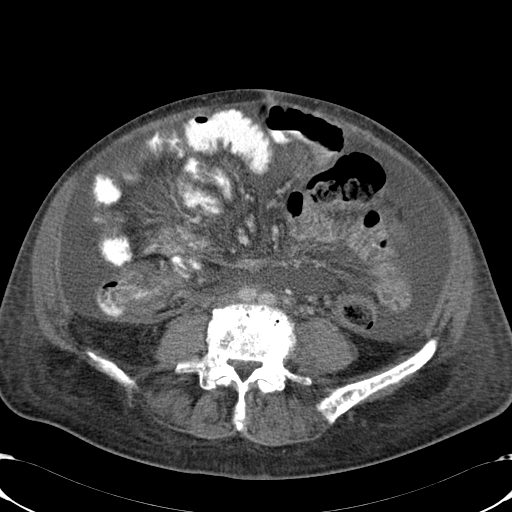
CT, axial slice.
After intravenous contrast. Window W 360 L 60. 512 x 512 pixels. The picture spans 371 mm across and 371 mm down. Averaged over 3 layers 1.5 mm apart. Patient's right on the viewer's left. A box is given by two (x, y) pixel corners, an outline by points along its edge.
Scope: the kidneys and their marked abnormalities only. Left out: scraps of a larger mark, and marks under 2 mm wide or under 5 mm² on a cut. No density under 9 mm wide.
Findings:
The slice lies below the level of the kidneys, by less than 3 cm; no kidney tissue is cut.